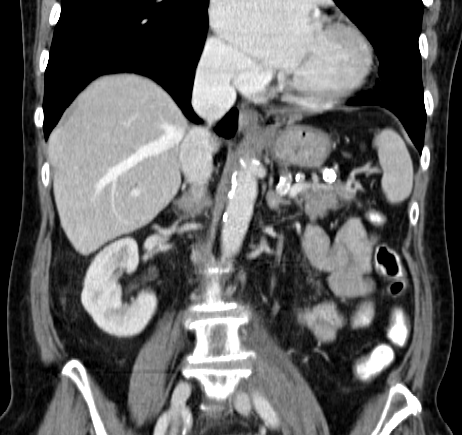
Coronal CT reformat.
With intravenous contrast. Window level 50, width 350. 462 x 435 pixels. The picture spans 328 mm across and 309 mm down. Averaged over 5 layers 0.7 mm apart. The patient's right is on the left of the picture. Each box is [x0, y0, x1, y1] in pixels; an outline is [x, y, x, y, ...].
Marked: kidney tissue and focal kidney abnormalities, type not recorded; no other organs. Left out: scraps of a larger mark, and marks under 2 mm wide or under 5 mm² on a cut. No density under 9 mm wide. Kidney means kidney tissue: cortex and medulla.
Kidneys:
Right kidney [80, 235, 160, 339]. The left kidney is not seen on this cut.
No focal abnormality is marked in the right kidney on this image.